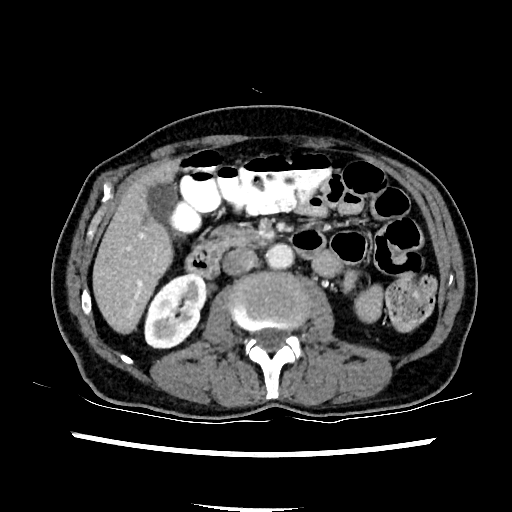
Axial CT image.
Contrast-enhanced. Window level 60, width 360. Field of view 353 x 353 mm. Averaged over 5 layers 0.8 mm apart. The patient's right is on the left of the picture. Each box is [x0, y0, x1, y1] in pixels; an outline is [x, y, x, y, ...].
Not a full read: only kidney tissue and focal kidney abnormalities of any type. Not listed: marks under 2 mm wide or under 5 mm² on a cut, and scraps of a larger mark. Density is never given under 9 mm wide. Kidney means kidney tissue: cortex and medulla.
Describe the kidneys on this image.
The right renal parenchyma is at [143, 272, 208, 350]. No left kidney on this image.